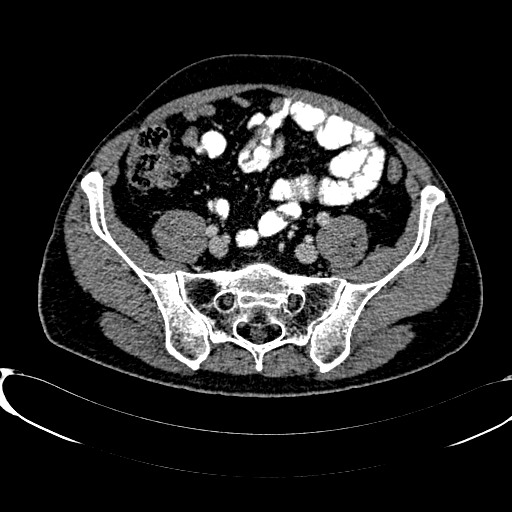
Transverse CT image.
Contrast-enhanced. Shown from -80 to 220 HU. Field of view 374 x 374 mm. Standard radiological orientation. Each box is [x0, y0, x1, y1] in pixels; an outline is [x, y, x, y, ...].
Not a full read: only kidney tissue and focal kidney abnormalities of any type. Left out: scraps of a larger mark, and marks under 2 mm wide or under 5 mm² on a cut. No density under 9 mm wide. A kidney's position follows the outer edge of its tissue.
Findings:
The slice lies below the level of the kidneys, by roughly 9 cm; no kidney tissue is cut.